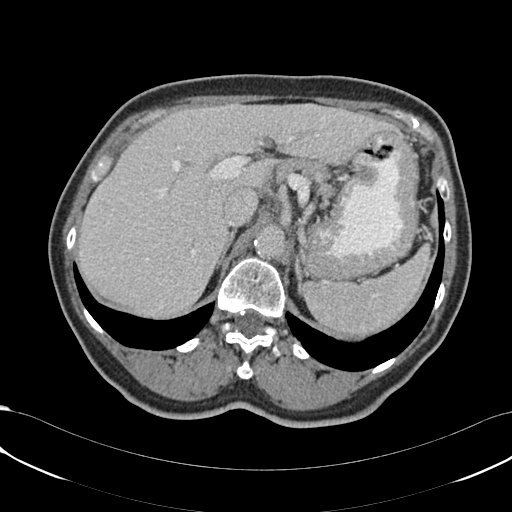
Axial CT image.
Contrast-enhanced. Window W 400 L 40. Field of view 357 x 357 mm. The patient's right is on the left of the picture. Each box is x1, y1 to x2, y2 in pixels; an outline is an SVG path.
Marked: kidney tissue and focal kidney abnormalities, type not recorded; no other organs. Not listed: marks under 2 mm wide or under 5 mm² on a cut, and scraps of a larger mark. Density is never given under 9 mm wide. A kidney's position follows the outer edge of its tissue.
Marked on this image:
This slice is about 3 cm above the level of the kidneys and shows no kidney.